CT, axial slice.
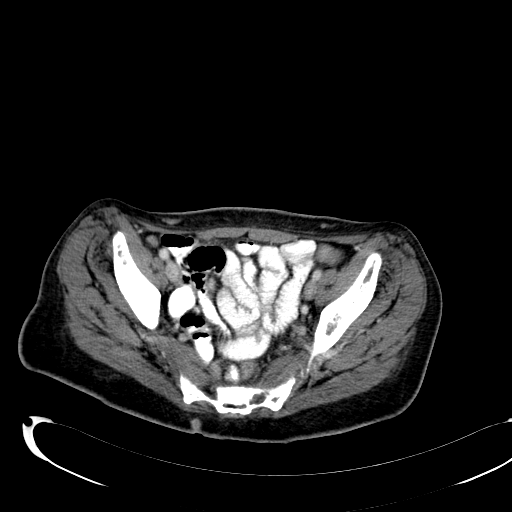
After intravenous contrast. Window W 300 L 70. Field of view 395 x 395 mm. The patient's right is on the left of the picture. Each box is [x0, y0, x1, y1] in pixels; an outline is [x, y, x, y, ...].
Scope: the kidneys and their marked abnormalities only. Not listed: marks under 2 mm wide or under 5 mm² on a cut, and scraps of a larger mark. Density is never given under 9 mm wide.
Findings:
No kidney is on this slice, which lies about 9 cm below the level of the kidneys.